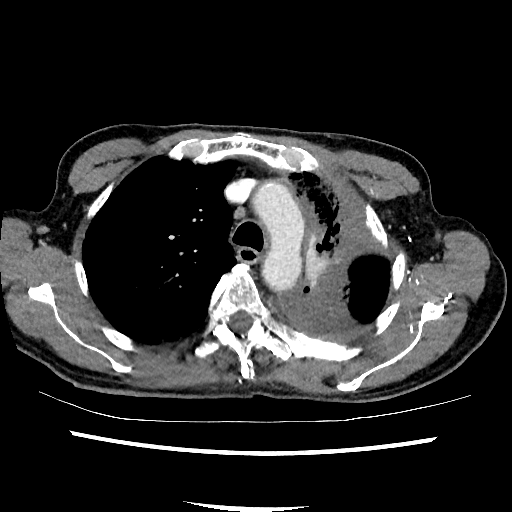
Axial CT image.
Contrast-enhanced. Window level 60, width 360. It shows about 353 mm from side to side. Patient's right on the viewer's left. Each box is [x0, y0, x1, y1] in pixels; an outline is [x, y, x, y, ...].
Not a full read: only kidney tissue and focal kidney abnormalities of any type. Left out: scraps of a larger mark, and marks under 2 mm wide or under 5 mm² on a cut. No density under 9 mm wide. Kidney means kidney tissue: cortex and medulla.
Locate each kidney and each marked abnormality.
No kidney is on this slice, which lies roughly 18 cm above the level of the kidneys.